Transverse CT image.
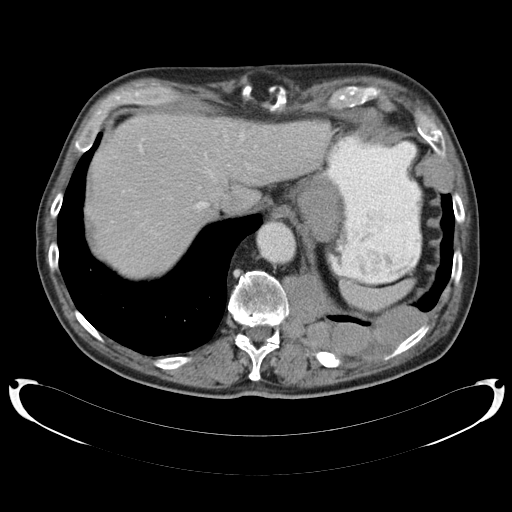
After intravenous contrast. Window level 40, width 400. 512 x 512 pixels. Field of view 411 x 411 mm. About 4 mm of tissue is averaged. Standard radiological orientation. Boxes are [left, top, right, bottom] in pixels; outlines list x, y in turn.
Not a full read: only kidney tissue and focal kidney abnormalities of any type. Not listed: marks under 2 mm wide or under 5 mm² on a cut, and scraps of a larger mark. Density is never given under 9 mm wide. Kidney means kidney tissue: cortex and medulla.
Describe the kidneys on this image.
This slice is about 3 cm above the level of the kidneys and shows no kidney.